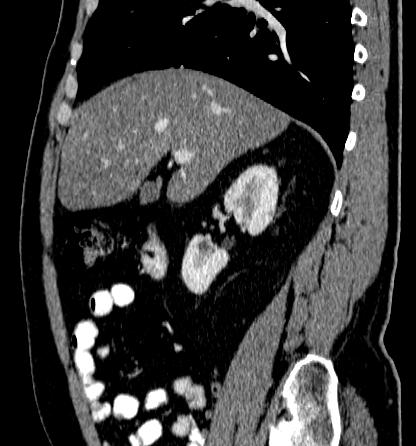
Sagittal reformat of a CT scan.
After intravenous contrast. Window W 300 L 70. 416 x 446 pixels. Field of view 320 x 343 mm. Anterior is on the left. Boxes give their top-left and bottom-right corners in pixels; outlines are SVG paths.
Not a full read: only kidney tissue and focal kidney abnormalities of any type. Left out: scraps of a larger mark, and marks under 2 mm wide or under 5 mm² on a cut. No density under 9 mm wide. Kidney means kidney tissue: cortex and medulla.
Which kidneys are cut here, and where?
Right kidney tissue: in two parts, outline M197 234H202L206 239L198 243V248L201 253L207 252L209 242L212 244H216L218 249L227 250L230 256V261L227 264V266L216 274L215 279L207 292H204L202 294H195L193 292H190L182 280L181 275L182 263L184 260L186 248L193 236Z and outline M250 166H273L276 168L279 179V191L277 199L278 203L274 212L272 222L263 232L253 237L244 226H239L237 224L234 215L224 206V195L227 189L238 178L241 173Z.
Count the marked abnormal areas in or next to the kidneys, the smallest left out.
One.
- 1.0 x 0.9 cm focal lesion of the right kidney, at x1=197 y1=239 x2=209 y2=254; about 35 HU inside, lower than the kidney tissue beside it (about 135 HU).